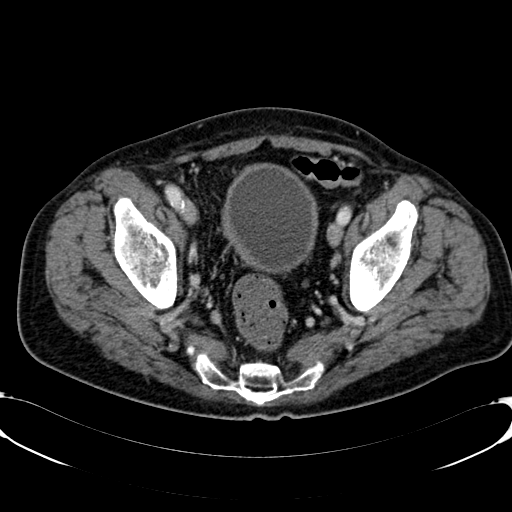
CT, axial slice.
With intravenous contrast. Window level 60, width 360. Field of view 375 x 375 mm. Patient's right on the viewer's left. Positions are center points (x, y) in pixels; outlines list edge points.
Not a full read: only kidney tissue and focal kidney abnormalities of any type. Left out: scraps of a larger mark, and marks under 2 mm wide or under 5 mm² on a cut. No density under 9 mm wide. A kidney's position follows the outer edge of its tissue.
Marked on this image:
This slice is about 14 cm below the level of the kidneys and shows no kidney.